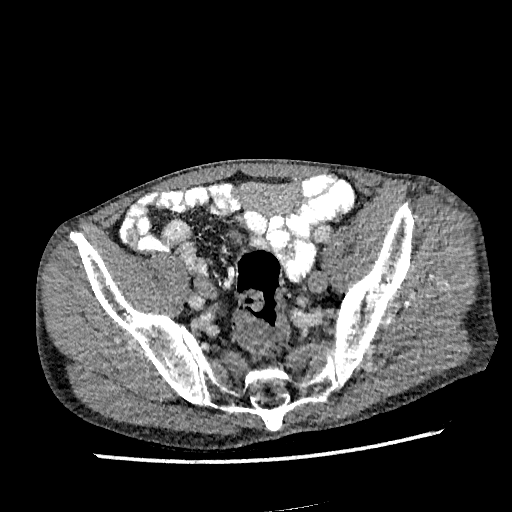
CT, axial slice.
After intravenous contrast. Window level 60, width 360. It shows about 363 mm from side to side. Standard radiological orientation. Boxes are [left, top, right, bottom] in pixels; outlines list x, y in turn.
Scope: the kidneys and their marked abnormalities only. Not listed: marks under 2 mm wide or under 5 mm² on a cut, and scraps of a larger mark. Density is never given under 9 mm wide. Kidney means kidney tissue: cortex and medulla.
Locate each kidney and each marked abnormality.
The slice lies below the level of the kidneys, by about 8 cm; no kidney tissue is cut.